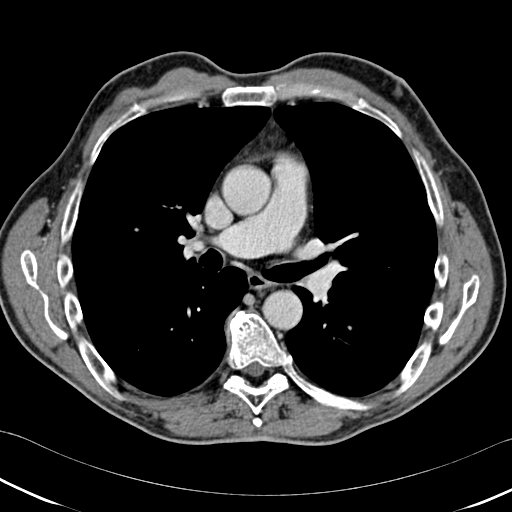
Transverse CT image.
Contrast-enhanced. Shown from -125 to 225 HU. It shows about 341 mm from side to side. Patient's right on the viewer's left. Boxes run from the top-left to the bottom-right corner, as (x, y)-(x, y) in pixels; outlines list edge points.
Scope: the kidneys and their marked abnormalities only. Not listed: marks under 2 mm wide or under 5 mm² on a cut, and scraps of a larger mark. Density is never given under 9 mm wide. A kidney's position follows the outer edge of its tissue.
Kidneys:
The slice lies above the level of the kidneys, by roughly 13 cm; no kidney tissue is cut.